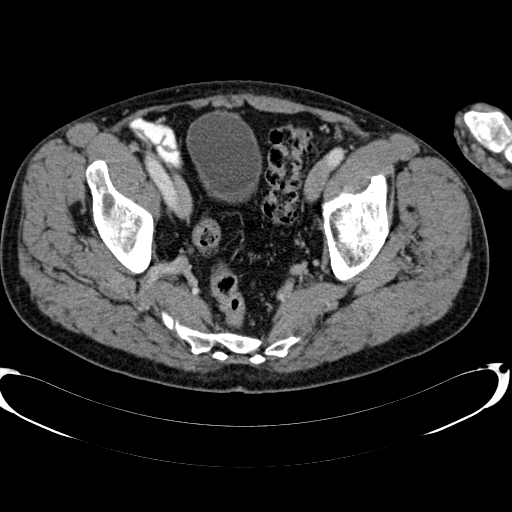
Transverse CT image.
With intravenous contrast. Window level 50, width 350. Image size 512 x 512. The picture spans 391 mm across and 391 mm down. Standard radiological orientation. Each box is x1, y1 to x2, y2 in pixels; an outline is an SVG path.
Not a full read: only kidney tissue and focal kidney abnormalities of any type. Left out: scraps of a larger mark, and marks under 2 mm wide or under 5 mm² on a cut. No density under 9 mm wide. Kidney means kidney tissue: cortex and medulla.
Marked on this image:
No kidney is on this slice, which lies about 13 cm below the level of the kidneys.